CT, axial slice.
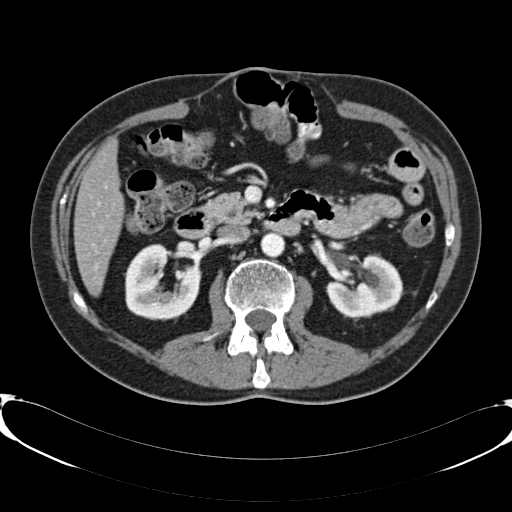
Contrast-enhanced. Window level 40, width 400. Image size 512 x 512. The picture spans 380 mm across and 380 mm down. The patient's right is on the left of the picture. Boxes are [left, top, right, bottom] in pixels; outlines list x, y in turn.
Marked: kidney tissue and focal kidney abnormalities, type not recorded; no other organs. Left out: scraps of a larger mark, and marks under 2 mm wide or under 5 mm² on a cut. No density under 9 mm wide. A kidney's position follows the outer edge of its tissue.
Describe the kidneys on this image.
Right kidney [124, 243, 203, 321]; the slice crosses its mid portion. Left kidney [325, 253, 404, 320]; the slice crosses its mid portion.
No focal abnormality is marked in either kidney on this image.